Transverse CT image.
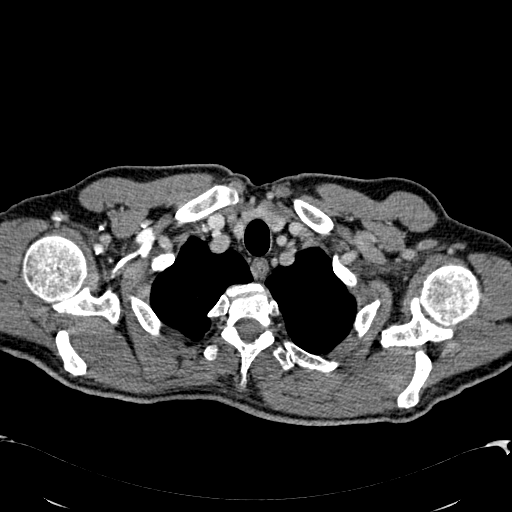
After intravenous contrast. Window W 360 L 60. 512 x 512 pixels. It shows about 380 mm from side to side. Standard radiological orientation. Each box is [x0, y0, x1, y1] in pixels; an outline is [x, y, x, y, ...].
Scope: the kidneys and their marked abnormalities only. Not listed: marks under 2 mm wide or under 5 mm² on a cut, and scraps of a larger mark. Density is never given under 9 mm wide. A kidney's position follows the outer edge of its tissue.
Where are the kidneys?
The slice lies above the level of the kidneys, by about 24 cm; no kidney tissue is cut.
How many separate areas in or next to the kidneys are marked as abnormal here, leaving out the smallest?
None.